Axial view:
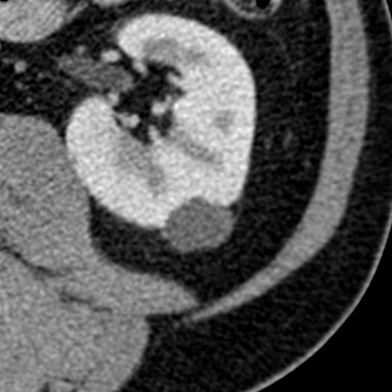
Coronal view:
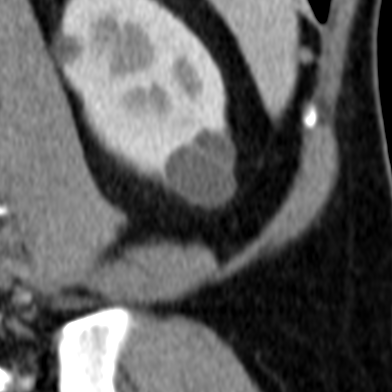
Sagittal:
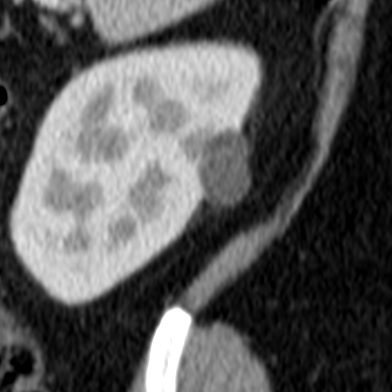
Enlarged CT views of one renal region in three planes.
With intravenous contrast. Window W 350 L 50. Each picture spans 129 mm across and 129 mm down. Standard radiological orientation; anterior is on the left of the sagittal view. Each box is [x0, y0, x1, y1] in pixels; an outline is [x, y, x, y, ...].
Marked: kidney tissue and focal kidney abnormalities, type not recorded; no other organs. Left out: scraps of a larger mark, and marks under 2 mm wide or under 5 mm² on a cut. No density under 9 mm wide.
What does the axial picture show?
Left kidney tissue: outline [135, 14, 167, 14, 169, 16, 178, 16, 188, 21, 199, 23, 208, 30, 212, 30, 239, 52, 255, 84, 255, 126, 253, 128, 253, 139, 251, 141, 251, 156, 248, 161, 248, 171, 239, 195, 230, 206, 226, 204, 209, 202, 202, 198, 189, 200, 178, 207, 168, 217, 163, 230, 144, 227, 137, 222, 132, 222, 110, 211, 99, 202, 90, 193, 78, 174, 67, 148, 67, 124, 70, 120, 72, 121, 74, 119, 76, 113, 90, 99, 104, 99, 125, 129, 136, 137, 155, 135, 167, 128, 175, 110, 186, 99, 186, 88, 181, 80, 169, 68, 161, 65, 150, 65, 142, 61, 135, 61, 124, 56, 125, 54, 119, 50, 119, 21, 126, 16, 133, 16], at the level of its mid portion.
- 23 by 17 mm focal abnormality of the left kidney, posterior part, at [161, 196, 235, 253]; mean about 20 HU, hypodense to the adjacent parenchyma (150 HU).
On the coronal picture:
Left kidney tissue: outline [74, 0, 150, 0, 176, 19, 192, 38, 209, 53, 217, 65, 219, 75, 224, 84, 225, 93, 226, 127, 224, 131, 210, 132, 206, 129, 203, 129, 190, 144, 181, 146, 168, 158, 162, 176, 147, 173, 116, 154, 99, 137, 83, 108, 79, 94, 73, 89, 63, 71, 63, 65, 74, 58, 80, 51, 79, 45, 61, 31, 63, 19].
Focal abnormality of the left kidney, medial upper pole, 11 by 10 mm, at [49, 33, 83, 69].
Focal abnormality of the left kidney, lateral part, 27 by 25 mm, at [162, 126, 239, 211].
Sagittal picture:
Left kidney tissue: outline [205, 44, 217, 45, 222, 48, 242, 49, 249, 52, 256, 56, 262, 73, 262, 80, 256, 98, 242, 128, 240, 130, 232, 128, 226, 129, 202, 142, 200, 145, 202, 158, 198, 171, 199, 179, 202, 188, 212, 196, 214, 201, 212, 203, 205, 200, 202, 201, 187, 226, 169, 246, 112, 290, 103, 293, 95, 300, 78, 306, 65, 305, 54, 300, 27, 271, 21, 258, 16, 253, 11, 235, 12, 210, 34, 150, 37, 133, 52, 102, 77, 74, 85, 72, 94, 64, 129, 53, 141, 53, 146, 50, 191, 47].
The left kidney has a focal abnormality of 27 by 18 mm, posterior mid portion, at [196, 126, 251, 211].
The focal abnormality at [161, 196, 235, 253] (axial), [162, 126, 239, 211] (coronal) and [196, 126, 251, 211] (sagittal) is one and the same: left kidney, posterior mid portion, 24 x 17 x 27 mm (transverse x AP x craniocaudal).